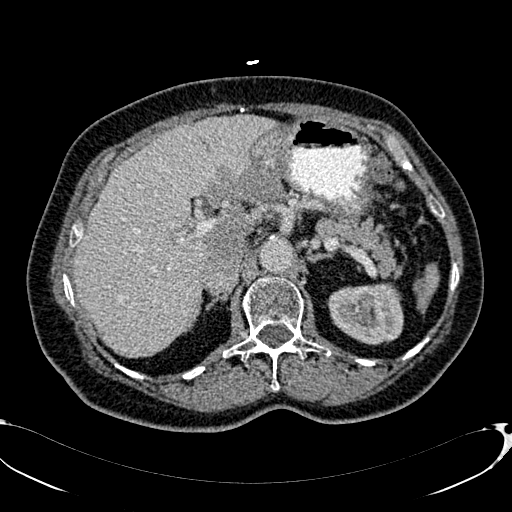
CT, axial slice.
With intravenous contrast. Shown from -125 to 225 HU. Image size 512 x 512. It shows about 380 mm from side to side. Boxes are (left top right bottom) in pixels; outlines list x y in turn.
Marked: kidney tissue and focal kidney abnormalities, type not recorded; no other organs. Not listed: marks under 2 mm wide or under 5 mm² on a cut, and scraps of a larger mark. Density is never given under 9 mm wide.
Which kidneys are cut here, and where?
No right kidney on this image. The left renal parenchyma is at (326 283 405 347), cut through its upper pole.
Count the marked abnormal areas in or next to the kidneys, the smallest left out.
None.
No focal abnormality is marked in the left kidney on this image.